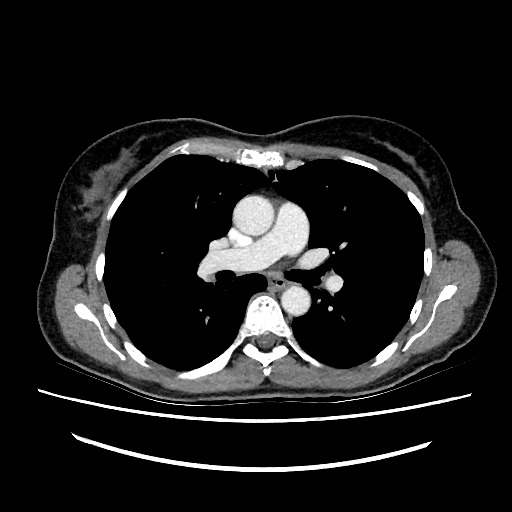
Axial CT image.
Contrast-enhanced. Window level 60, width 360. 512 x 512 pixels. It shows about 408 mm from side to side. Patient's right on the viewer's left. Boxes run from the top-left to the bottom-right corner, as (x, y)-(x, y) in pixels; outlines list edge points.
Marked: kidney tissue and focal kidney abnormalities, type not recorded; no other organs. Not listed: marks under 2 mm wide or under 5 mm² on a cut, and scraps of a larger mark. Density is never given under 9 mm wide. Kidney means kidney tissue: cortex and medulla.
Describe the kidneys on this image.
The slice lies above the level of the kidneys, by roughly 14 cm; no kidney tissue is cut.